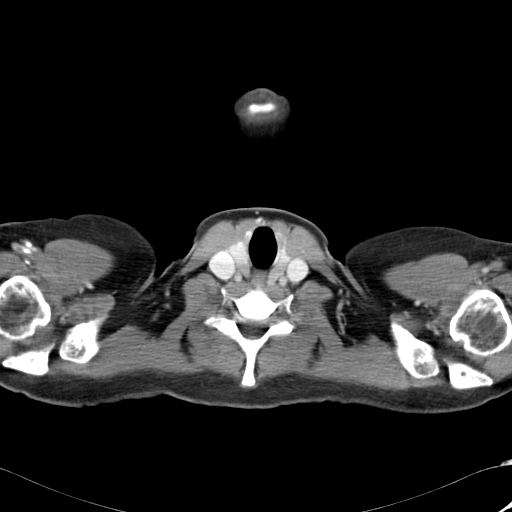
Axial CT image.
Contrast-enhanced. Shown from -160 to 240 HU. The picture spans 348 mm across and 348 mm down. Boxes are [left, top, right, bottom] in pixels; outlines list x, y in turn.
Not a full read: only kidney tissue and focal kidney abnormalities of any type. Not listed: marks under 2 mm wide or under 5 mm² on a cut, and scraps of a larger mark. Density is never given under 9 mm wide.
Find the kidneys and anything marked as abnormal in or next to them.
The slice lies above the level of the kidneys, by roughly 28 cm; no kidney tissue is cut.